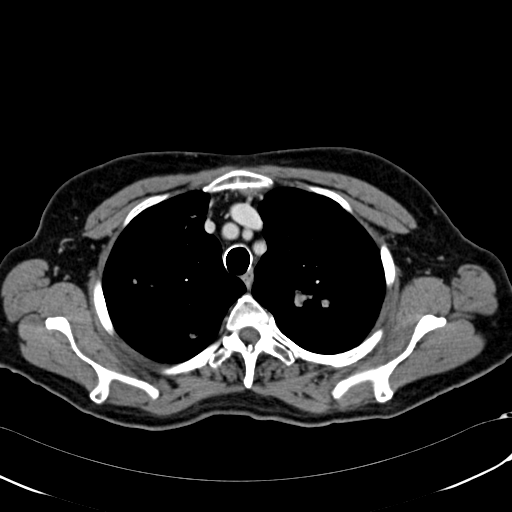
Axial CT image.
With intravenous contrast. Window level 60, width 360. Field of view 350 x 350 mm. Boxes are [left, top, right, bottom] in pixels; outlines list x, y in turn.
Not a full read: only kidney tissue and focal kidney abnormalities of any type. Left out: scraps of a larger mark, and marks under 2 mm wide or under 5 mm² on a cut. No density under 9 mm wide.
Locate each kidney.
No kidney is on this slice, which lies about 22 cm above the level of the kidneys.
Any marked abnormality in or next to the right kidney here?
No.
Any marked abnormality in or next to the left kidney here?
No.